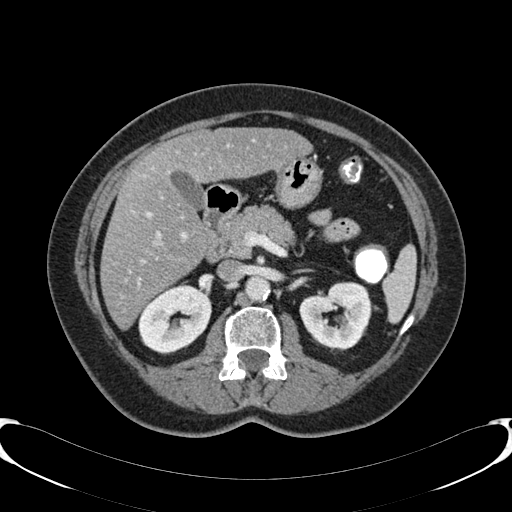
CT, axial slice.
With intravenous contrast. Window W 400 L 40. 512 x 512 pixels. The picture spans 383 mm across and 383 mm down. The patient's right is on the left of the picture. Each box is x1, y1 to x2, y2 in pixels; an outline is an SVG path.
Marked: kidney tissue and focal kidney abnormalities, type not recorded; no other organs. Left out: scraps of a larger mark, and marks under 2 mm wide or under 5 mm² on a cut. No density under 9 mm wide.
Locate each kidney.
The right renal parenchyma is at x1=137 y1=283 x2=214 y2=355. Left kidney tissue: x1=297 y1=280 x2=373 y2=351.
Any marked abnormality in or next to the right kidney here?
No. The right kidney shows no marked focal abnormality here.
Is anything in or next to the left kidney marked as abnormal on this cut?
No. No focal abnormality is marked in the left kidney on this image.